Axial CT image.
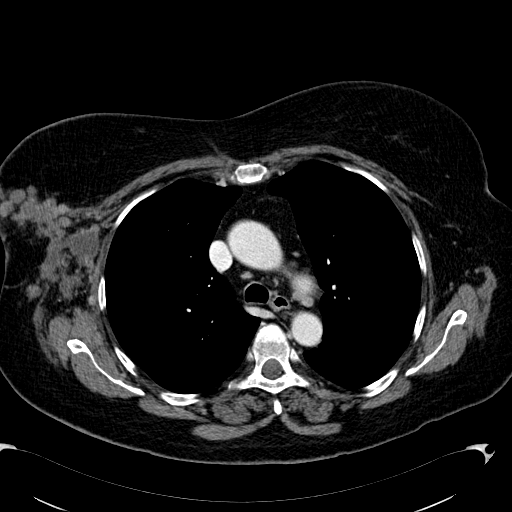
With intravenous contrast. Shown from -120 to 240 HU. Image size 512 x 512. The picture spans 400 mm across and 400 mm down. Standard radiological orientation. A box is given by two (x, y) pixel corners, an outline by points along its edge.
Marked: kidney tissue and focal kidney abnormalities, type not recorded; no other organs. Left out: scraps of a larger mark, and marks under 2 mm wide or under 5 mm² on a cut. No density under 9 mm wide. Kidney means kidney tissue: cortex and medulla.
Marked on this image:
This slice is about 16 cm above the level of the kidneys and shows no kidney.